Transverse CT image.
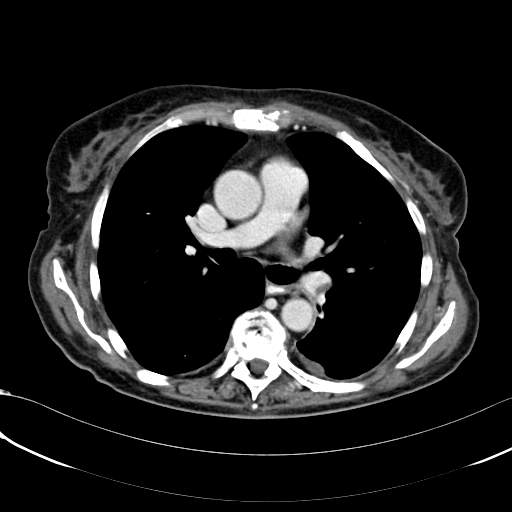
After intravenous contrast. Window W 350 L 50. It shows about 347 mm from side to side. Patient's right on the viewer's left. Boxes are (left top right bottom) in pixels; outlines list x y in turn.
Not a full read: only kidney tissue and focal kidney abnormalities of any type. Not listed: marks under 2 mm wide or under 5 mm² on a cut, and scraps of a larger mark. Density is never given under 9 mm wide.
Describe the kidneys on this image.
The slice lies above the level of the kidneys, by roughly 11 cm; no kidney tissue is cut.